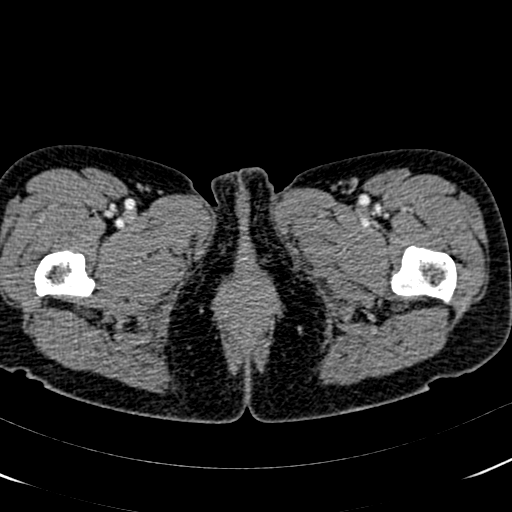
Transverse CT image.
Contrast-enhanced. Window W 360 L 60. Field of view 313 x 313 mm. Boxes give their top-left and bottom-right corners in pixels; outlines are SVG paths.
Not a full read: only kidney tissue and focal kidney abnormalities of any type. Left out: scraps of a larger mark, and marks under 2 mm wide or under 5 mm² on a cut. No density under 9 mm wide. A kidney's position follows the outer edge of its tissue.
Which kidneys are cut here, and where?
This slice is about 23 cm below the level of the kidneys and shows no kidney.
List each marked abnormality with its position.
None.